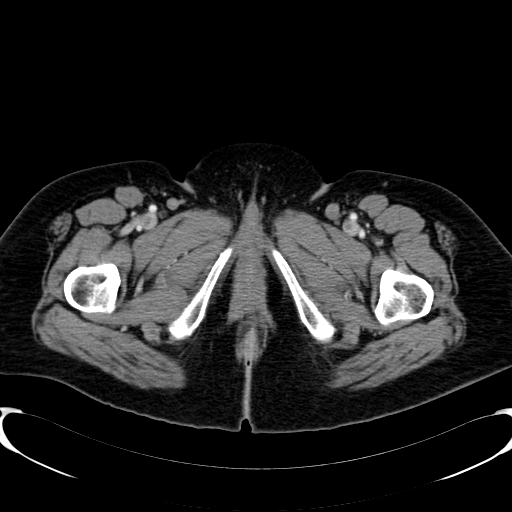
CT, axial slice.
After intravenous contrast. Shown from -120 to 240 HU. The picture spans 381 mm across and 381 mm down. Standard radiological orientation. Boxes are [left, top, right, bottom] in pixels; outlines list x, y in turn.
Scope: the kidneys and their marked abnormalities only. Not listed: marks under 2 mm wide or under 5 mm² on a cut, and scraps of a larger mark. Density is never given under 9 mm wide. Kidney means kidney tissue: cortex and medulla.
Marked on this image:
The slice lies below the level of the kidneys, by roughly 21 cm; no kidney tissue is cut.